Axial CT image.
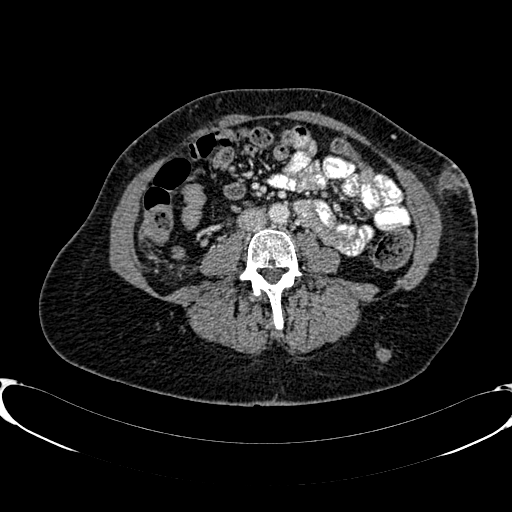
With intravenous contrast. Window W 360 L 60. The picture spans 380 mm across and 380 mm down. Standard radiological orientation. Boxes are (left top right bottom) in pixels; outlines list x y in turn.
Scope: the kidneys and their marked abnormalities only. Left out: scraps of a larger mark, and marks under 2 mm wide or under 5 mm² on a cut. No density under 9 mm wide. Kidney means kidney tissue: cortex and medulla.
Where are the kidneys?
This slice is less than 3 cm below the level of the kidneys and shows no kidney.
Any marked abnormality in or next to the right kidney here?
No.
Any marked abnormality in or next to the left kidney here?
No.